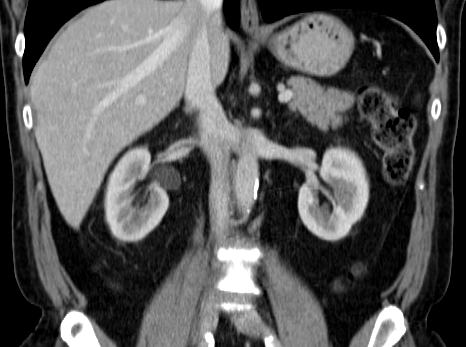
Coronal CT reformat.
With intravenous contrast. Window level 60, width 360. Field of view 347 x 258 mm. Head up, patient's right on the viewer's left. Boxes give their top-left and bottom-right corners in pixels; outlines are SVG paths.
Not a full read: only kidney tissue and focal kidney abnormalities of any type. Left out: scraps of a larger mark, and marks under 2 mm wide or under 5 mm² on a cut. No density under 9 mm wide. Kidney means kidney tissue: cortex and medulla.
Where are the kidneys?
The right renal parenchyma is at x1=103 y1=146 x2=171 y2=245. Left kidney x1=296 y1=146 x2=371 y2=243.
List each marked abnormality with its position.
No focal abnormality is recorded in either kidney on this cut.